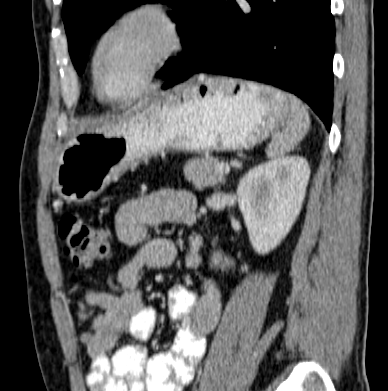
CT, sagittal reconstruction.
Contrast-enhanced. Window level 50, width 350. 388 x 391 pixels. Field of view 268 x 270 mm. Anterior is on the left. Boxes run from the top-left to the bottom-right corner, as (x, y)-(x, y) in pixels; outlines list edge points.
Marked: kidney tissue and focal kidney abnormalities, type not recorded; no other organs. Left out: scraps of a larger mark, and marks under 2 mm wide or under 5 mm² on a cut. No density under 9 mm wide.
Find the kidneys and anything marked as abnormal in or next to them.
The left renal parenchyma is at (235, 154)-(311, 256).
The left kidney shows no marked abnormality here.